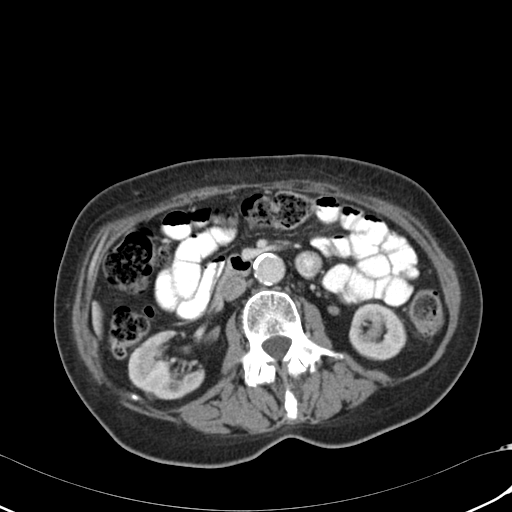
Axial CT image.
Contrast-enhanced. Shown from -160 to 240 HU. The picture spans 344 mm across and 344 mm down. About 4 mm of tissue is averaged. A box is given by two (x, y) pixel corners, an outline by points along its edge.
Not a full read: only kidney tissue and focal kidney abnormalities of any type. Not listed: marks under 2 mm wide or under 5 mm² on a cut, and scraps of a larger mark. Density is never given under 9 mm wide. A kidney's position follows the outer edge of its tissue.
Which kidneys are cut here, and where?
Right kidney tissue: (127, 329)-(206, 401); the slice crosses its middle third. Left kidney tissue: (348, 302)-(408, 362), at the level of its lower third.
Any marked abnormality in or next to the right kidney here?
Yes. Abnormality of the right kidney, posterior part, 6 x 5 mm, at (146, 391)-(157, 402). 8 x 6 mm abnormality of the right kidney, posteromedial part, at (168, 380)-(181, 392).
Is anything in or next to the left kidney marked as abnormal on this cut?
None to list on this cut.